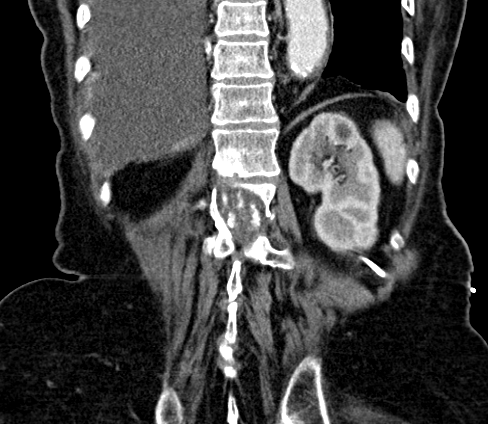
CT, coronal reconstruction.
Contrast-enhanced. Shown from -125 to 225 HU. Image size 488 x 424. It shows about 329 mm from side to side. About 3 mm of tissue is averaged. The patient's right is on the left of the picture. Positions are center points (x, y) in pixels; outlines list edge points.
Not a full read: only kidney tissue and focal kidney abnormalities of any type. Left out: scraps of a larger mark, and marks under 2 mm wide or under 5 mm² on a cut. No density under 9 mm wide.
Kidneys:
The right kidney is absent. Left kidney tissue: outline (326, 112) (342, 113) (355, 123) (360, 135) (371, 151) (372, 160) (378, 175) (380, 186) (380, 201) (377, 213) (377, 237) (371, 245) (360, 251) (338, 252) (331, 250) (325, 245) (315, 230) (315, 214) (322, 203) (323, 196) (320, 192) (306, 192) (299, 185) (292, 181) (289, 172) (289, 159) (295, 140) (320, 113).
13 x 11 mm abnormality of the left kidney, lateral upper pole, at center (343, 132); average density 5 HU, hypodense to the adjacent parenchyma (115 HU).